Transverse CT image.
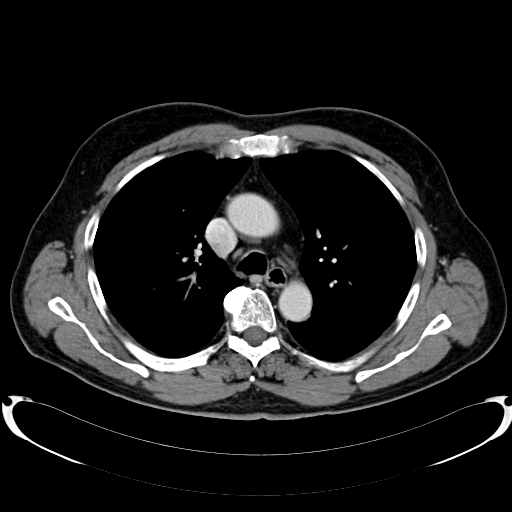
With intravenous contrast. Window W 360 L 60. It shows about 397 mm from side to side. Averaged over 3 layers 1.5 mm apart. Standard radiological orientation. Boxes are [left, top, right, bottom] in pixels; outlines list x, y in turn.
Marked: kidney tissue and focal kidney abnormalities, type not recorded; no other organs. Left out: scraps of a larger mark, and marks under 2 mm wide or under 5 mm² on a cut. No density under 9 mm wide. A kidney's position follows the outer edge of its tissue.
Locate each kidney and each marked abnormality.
This slice is about 19 cm above the level of the kidneys and shows no kidney.